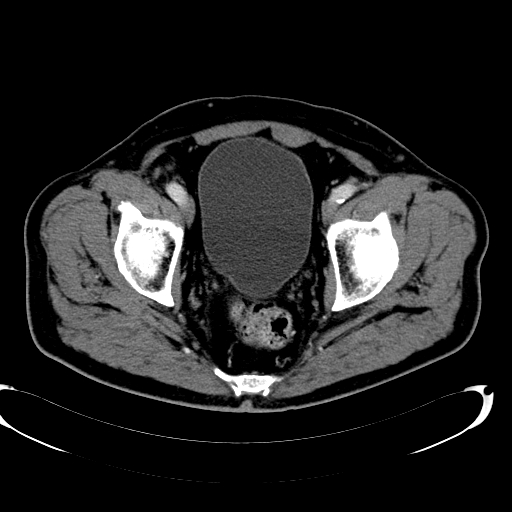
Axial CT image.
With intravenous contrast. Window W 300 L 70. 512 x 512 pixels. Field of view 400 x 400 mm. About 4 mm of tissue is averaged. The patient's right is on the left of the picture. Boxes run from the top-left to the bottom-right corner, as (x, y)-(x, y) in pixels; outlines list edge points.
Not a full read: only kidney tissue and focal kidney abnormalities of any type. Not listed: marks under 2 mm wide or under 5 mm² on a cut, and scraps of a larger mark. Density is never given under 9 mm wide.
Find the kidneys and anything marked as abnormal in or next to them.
This slice is about 14 cm below the level of the kidney and shows no kidney.